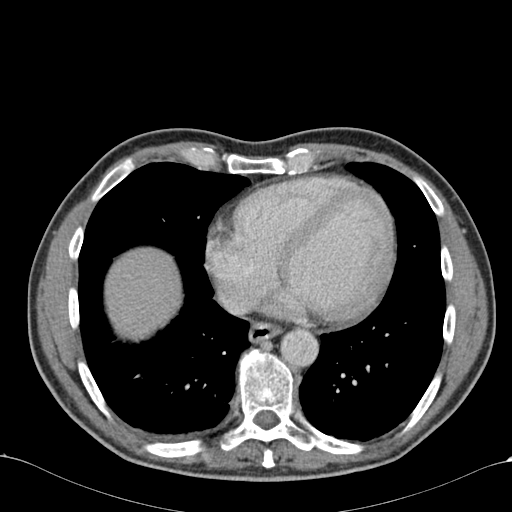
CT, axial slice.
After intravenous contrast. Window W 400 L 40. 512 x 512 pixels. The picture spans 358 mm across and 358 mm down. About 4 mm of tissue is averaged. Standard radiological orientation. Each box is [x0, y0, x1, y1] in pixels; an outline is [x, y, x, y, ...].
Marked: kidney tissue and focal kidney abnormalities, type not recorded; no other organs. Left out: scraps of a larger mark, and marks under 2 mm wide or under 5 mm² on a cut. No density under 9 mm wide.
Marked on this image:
This slice is roughly 9 cm above the level of the kidney and shows no kidney.